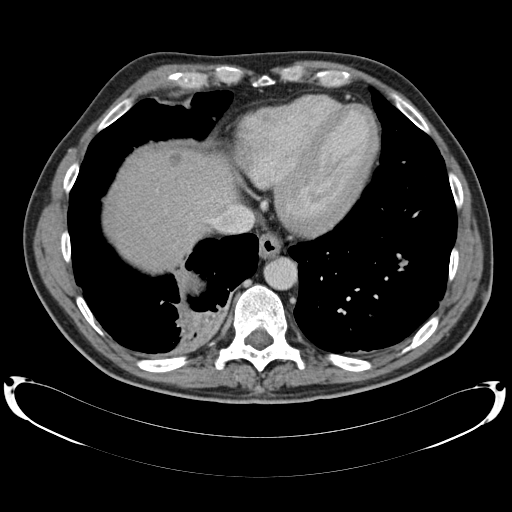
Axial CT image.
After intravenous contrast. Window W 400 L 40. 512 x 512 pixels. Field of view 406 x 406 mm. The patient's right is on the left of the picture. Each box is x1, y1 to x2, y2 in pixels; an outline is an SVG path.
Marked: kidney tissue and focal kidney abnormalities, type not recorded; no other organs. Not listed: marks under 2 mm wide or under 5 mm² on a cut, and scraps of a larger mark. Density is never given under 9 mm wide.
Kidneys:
This slice is roughly 6 cm above the level of the kidneys and shows no kidney.